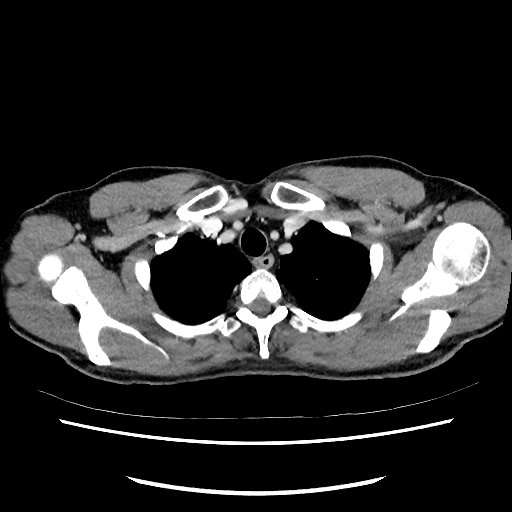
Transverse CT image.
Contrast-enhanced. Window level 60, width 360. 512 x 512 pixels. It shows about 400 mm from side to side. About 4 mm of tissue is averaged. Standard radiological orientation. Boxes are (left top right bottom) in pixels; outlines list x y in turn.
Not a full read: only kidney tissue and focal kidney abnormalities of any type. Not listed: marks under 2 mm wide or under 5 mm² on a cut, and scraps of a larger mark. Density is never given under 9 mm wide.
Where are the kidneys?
No kidney is on this slice, which lies about 26 cm above the level of the kidneys.
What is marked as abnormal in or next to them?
None.